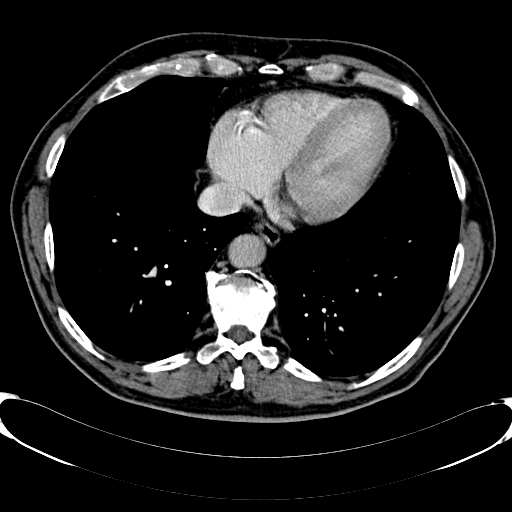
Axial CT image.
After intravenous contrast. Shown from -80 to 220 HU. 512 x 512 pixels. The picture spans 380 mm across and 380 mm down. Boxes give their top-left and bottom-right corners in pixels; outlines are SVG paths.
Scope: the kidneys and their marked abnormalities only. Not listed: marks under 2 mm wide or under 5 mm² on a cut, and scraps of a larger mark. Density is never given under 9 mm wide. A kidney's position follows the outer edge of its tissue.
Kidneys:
This slice is about 7 cm above the level of the kidneys and shows no kidney.